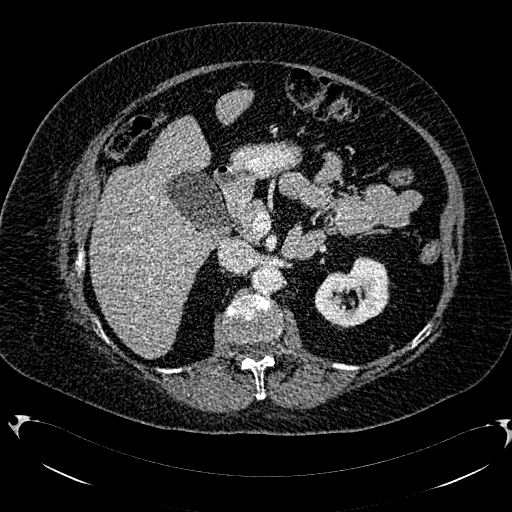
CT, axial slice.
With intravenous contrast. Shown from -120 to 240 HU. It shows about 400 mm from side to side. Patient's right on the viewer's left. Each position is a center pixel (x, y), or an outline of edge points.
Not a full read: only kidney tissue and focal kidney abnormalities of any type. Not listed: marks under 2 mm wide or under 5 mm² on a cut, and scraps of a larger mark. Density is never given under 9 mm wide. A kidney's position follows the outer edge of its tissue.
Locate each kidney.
The right kidney is not seen on this cut. Left kidney tissue: outline (361, 257) (380, 262) (387, 271) (387, 305) (384, 307) (380, 314) (371, 317) (365, 323) (355, 326) (342, 326) (332, 323) (331, 321) (326, 319) (318, 310) (315, 309) (316, 293) (319, 290) (320, 285) (325, 281) (325, 279) (329, 275) (333, 273) (341, 273) (344, 275) (350, 274) (356, 260) (360, 259), at the level of its upper third.
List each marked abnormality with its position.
None to list on this cut.